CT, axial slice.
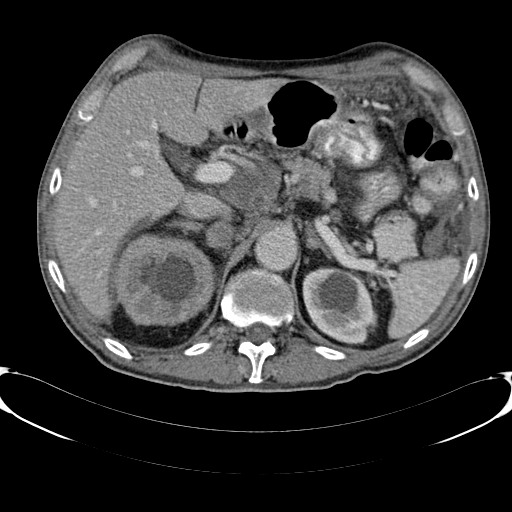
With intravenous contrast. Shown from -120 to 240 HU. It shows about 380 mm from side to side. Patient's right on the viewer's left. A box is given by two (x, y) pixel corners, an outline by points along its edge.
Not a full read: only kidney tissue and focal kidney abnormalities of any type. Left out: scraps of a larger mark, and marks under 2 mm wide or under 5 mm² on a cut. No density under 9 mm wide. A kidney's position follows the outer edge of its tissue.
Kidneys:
Right kidney tissue: (111, 232)-(216, 327). Left kidney tissue: outline (321, 267) (337, 267) (342, 270) (335, 271) (328, 276) (319, 285) (317, 289) (316, 299) (324, 310) (333, 310) (342, 314) (345, 314) (348, 313) (355, 306) (359, 296) (358, 286) (356, 281) (348, 274) (343, 272) (344, 270) (358, 275) (369, 290) (373, 302) (374, 318) (368, 329) (367, 340) (363, 344) (354, 345) (335, 341) (331, 337) (320, 332) (316, 326) (311, 322) (306, 307) (303, 303) (303, 282) (305, 277) (309, 273); the slice crosses its upper pole.
[{"finding": "focal abnormality", "kidney": "left", "site": "anterior part", "size": "33 x 31 mm", "density": "attenuation near 5 HU, near water density, darker than the nearby kidney tissue (about 100 HU)", "location": "(315, 270)-(360, 315)"}]
The right kidney shows no marked focal abnormality here.